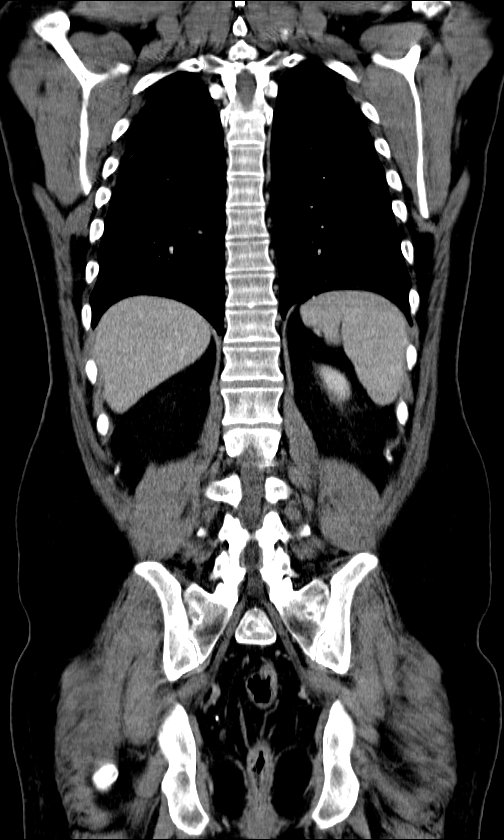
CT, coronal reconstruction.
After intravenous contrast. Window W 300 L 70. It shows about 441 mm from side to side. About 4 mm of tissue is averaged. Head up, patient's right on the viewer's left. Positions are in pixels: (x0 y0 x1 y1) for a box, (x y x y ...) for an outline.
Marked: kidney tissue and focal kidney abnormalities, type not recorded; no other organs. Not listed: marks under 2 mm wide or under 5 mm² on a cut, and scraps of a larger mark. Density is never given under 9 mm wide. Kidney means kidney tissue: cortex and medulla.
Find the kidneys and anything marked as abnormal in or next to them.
No right kidney on this image. Left kidney (318 364 352 402).
No focal abnormality is marked in the left kidney on this image.